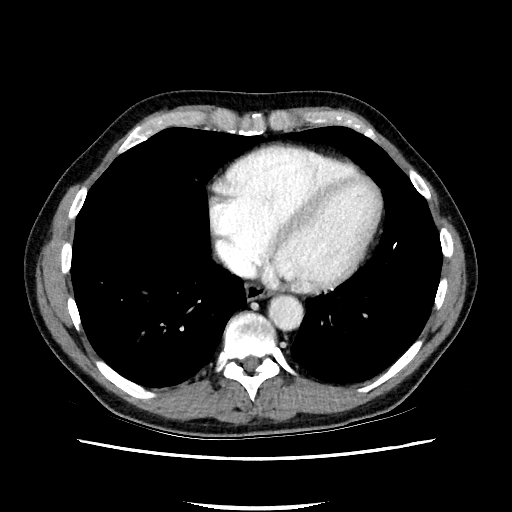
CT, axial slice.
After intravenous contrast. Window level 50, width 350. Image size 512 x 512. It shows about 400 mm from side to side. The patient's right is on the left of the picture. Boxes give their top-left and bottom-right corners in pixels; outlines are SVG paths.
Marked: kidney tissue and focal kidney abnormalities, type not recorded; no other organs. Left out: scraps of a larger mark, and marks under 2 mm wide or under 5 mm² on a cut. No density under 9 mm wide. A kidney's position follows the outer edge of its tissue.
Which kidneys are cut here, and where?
This slice is about 8 cm above the level of the kidneys and shows no kidney.
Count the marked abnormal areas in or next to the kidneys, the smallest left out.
None.